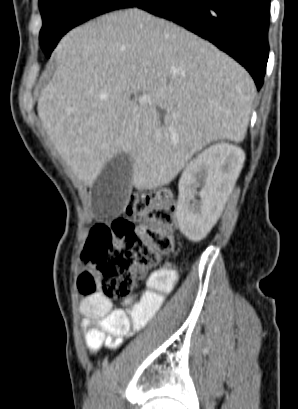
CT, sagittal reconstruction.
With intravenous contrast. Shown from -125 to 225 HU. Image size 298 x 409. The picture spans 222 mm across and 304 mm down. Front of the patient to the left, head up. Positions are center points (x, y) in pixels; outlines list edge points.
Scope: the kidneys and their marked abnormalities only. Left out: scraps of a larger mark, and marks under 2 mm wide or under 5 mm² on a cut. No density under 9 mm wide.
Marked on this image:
Right kidney tissue: outline (215, 143) (232, 143) (234, 145) (237, 145) (246, 154) (245, 163) (237, 178) (232, 194) (228, 199) (220, 218) (210, 232) (202, 240) (199, 242) (193, 242) (182, 234) (175, 221) (176, 217) (174, 212) (176, 209) (176, 204) (179, 195) (179, 184) (186, 165) (194, 157).
No focal abnormality is marked in the right kidney on this image.